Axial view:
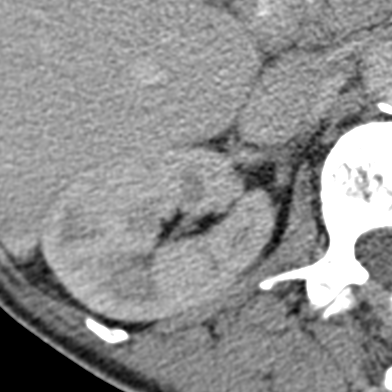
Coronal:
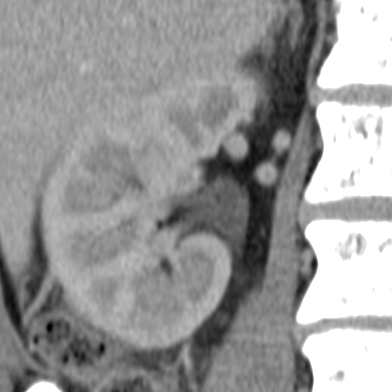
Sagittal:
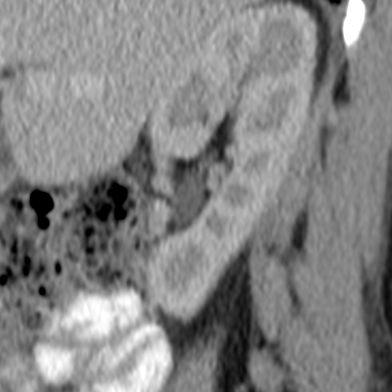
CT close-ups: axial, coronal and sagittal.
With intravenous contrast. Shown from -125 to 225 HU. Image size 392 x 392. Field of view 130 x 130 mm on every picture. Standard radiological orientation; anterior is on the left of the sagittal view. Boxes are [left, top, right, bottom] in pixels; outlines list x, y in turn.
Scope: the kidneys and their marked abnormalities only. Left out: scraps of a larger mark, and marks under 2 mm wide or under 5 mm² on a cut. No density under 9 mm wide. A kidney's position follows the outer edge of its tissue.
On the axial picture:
Right kidney tissue: [39, 144, 279, 325].
No focal abnormality is marked in the right kidney on this image.
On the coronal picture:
Right kidney tissue: [35, 64, 268, 356].
No lesion is recorded in the right kidney on this cut.
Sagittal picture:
Right kidney [141, 0, 320, 322].
No lesion is recorded in the right kidney on this cut.